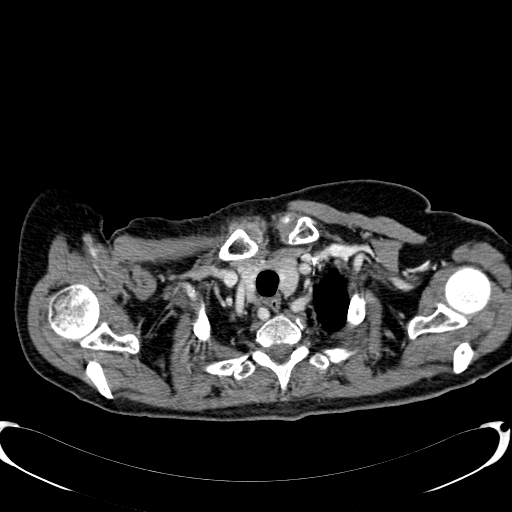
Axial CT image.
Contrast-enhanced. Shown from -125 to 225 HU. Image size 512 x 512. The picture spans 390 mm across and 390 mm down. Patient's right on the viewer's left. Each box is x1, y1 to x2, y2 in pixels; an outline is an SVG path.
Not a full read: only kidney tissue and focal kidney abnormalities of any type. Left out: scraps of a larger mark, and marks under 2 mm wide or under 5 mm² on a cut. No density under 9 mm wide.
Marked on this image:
No kidney is on this slice, which lies about 25 cm above the level of the kidney.